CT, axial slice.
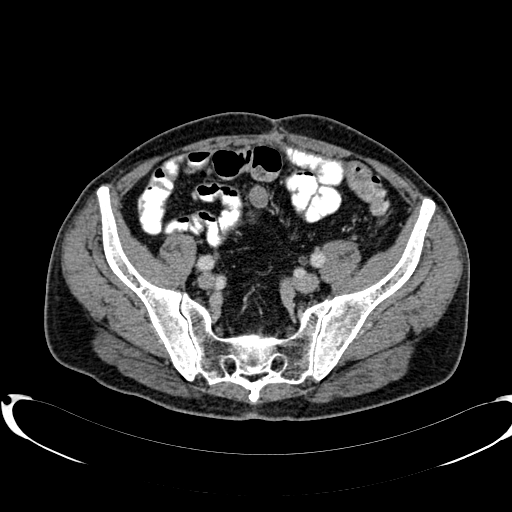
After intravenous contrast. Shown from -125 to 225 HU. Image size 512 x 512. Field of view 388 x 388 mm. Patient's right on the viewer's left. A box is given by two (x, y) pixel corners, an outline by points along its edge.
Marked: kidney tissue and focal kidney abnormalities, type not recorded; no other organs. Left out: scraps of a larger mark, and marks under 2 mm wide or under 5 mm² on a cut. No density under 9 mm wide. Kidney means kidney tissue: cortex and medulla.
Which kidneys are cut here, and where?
The slice lies below the level of the kidneys, by about 8 cm; no kidney tissue is cut.
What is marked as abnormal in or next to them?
None.